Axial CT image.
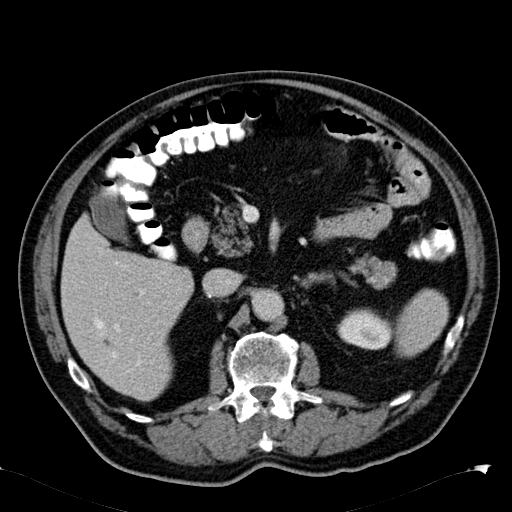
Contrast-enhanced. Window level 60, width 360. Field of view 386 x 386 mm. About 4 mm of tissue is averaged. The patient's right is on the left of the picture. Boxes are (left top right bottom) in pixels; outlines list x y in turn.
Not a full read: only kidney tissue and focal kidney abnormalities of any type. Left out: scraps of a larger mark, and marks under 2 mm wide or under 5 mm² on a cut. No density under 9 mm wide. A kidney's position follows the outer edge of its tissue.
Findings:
The right kidney is not seen on this cut. The left renal parenchyma is at (336 308 393 351), at the level of its upper pole.
The left kidney shows no marked lesion here.